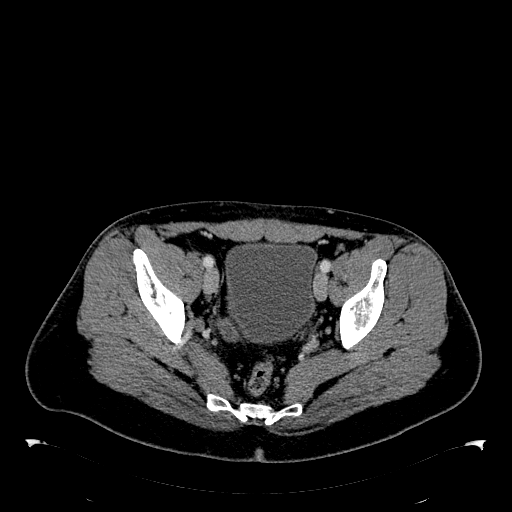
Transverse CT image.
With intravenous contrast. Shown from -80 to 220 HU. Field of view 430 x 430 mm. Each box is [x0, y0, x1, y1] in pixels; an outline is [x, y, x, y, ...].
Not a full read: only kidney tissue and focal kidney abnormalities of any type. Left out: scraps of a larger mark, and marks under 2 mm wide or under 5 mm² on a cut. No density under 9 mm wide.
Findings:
No kidney is on this slice, which lies roughly 16 cm below the level of the kidneys.